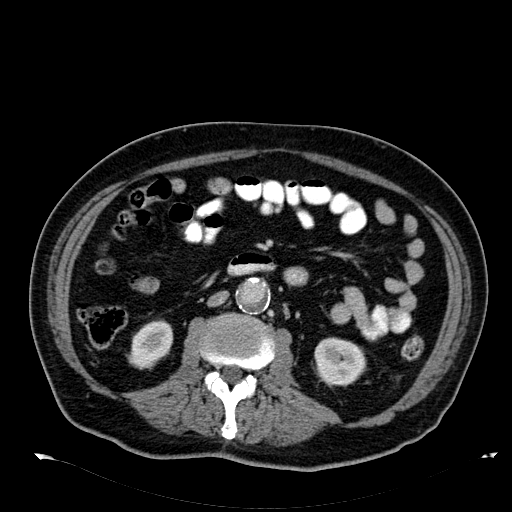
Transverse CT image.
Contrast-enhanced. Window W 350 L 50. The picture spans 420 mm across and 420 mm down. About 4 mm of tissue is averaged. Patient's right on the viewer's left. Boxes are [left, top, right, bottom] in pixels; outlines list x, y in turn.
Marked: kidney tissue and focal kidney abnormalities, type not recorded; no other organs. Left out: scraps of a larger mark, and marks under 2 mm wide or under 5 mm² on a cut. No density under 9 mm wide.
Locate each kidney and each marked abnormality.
Right kidney [128, 319, 175, 370], cut through its lower pole. Left kidney [313, 336, 368, 387], cut through its lower pole.
No abnormality is recorded in either kidney on this cut.